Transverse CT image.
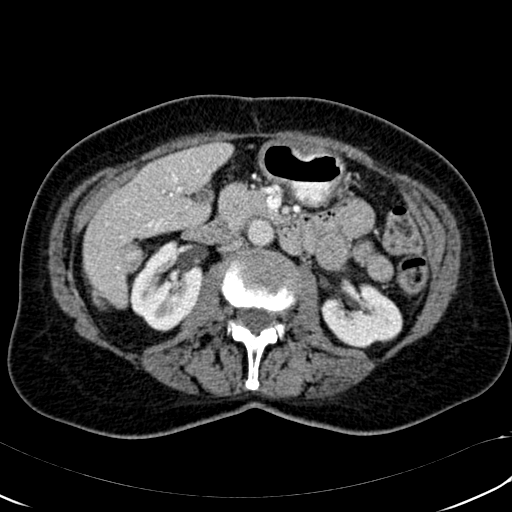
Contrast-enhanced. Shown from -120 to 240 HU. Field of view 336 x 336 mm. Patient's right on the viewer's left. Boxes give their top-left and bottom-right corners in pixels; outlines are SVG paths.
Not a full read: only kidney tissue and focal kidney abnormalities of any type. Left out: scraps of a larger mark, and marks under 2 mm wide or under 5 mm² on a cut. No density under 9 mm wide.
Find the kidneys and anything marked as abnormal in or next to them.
Right kidney tissue: x1=129 y1=240 x2=204 y2=333, cut through its mid portion. Left kidney tissue: x1=321 y1=282 x2=405 y2=349; the slice crosses its mid portion.
No abnormality is recorded in either kidney on this cut.